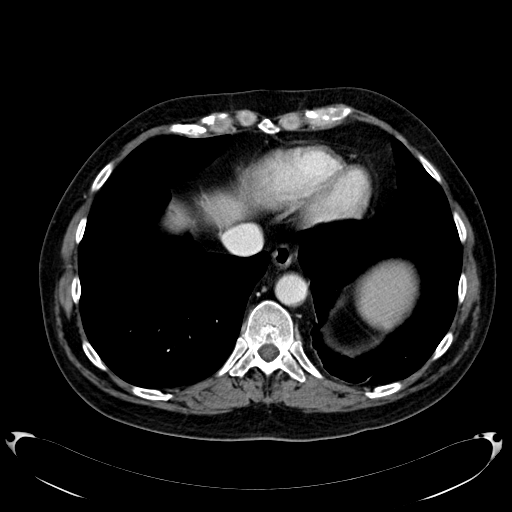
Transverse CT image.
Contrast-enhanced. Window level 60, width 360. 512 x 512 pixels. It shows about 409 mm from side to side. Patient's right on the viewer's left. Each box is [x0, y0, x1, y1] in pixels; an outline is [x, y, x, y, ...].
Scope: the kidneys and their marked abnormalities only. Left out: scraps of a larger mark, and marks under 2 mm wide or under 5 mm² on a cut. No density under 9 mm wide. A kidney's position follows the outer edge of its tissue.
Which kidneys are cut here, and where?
This slice is roughly 3 cm above the level of the kidneys and shows no kidney.
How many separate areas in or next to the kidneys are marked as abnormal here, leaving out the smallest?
None.